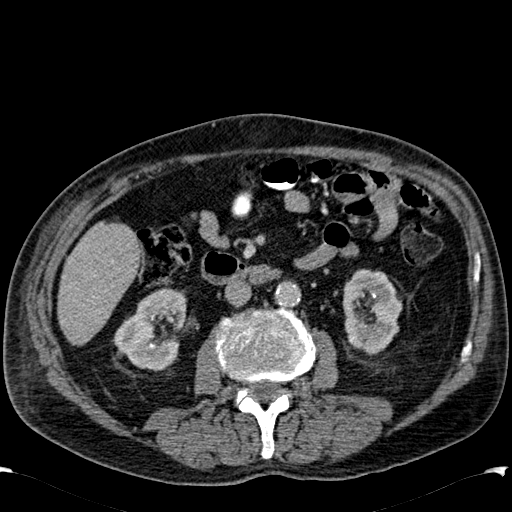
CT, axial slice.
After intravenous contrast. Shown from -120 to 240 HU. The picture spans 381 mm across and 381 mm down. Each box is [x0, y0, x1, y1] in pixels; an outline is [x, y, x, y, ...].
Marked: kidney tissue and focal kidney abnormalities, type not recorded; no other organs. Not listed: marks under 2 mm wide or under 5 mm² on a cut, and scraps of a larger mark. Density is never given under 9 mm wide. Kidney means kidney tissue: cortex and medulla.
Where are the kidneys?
The right renal parenchyma is at [112, 287, 188, 374]. The left renal parenchyma is at [341, 267, 404, 356].
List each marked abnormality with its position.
Focal abnormality of the left kidney, lateral part, 0.5 x 0.5 cm, at [396, 294, 404, 303].
No focal abnormality is marked in the right kidney on this image.